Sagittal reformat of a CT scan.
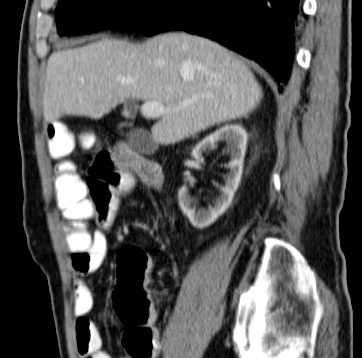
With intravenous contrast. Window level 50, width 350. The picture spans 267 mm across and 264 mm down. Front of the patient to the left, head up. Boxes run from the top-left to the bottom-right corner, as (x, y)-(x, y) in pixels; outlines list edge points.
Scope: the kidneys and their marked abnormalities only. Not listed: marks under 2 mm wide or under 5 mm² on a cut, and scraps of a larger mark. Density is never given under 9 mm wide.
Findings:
The right renal parenchyma is at (176, 121)-(250, 230).